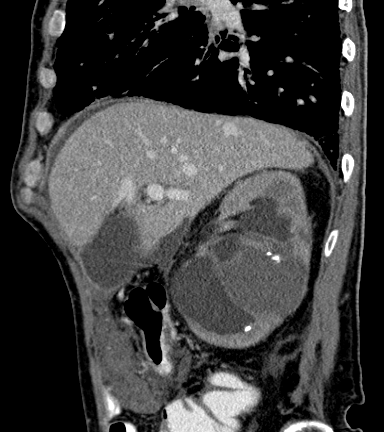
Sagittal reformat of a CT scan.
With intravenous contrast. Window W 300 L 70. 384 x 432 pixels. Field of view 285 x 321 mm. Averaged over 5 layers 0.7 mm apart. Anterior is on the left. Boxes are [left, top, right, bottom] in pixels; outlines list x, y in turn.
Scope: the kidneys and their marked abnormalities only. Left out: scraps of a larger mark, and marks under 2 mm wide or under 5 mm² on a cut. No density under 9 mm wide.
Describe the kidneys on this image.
Right kidney tissue: in three parts, outline [267, 310, 293, 311, 290, 315, 288, 315, 281, 323, 274, 327, 273, 331, 271, 331, 263, 340, 255, 343, 252, 346, 239, 348, 216, 346, 214, 344, 210, 344, 206, 341, 201, 340, 191, 330, 191, 325, 204, 326, 218, 331, 222, 335, 235, 334, 237, 332, 242, 332, 246, 330, 250, 326, 250, 324, 255, 318, 253, 313, 261, 313], outline [271, 171, 286, 172, 292, 175, 297, 180, 305, 200, 307, 212, 311, 217, 312, 231, 290, 232, 289, 227, 291, 223, 283, 217, 282, 212, 267, 198, 258, 199, 242, 211, 221, 220, 219, 219, 220, 210, 225, 197, 238, 183, 254, 175] and [295, 242, 314, 265].
Lesion of the right kidney, 7.7 x 6.4 cm, outline [293, 231, 310, 231, 312, 234, 311, 244, 307, 249, 297, 255, 310, 265, 310, 269, 305, 279, 306, 290, 304, 298, 299, 305, 293, 310, 282, 312, 269, 310, 262, 313, 253, 313, 246, 308, 237, 306, 222, 288, 221, 282, 215, 272, 217, 267, 233, 254, 240, 241, 281, 237, 286, 236, 288, 233]; average density 35 HU.